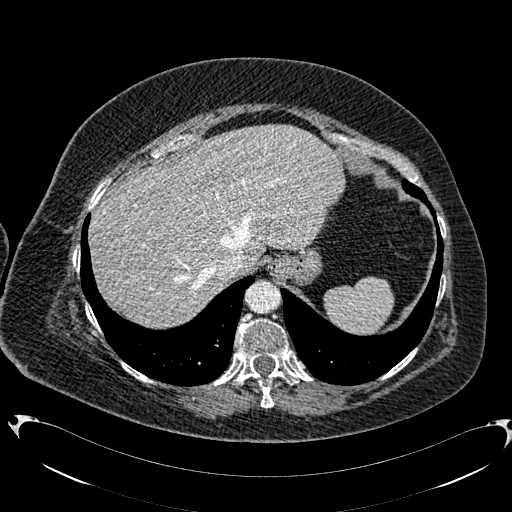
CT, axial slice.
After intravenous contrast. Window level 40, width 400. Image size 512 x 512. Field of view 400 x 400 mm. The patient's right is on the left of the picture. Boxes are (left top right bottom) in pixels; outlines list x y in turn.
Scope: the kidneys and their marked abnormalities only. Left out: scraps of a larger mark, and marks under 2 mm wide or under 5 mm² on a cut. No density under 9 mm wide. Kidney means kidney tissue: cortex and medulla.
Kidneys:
The slice lies above the level of the kidneys, by about 5 cm; no kidney tissue is cut.